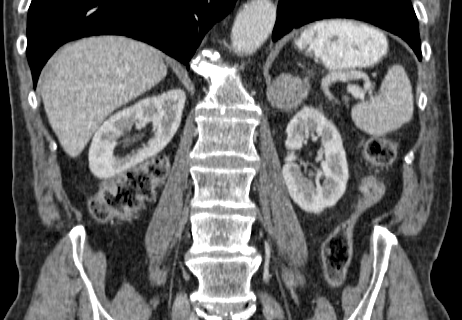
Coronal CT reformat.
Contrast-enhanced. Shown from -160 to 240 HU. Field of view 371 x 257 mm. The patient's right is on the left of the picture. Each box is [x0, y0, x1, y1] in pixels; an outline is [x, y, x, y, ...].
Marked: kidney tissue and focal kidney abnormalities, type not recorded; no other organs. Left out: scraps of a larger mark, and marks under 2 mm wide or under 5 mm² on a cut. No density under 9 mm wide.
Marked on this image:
The right renal parenchyma is at [87, 88, 187, 181]. The left renal parenchyma is at [280, 105, 351, 215].
No lesion is recorded in either kidney on this cut.